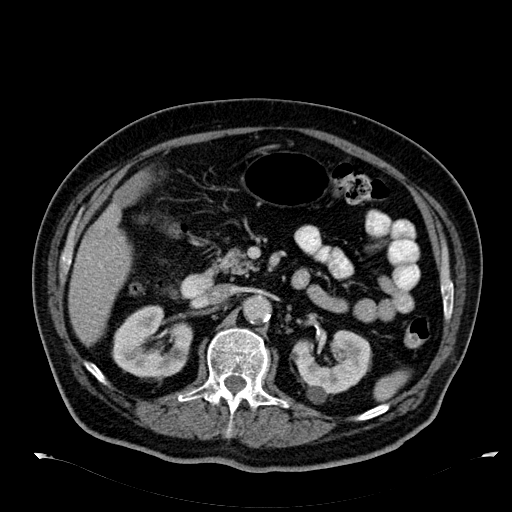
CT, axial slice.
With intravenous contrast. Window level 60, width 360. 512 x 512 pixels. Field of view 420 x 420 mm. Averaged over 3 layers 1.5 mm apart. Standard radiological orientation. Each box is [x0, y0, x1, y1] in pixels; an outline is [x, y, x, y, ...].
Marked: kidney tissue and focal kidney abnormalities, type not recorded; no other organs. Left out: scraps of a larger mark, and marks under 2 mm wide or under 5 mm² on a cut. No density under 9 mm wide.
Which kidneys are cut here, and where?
Right kidney tissue: in two parts, outline [149, 306, 161, 307, 163, 311, 163, 318, 156, 332, 145, 341, 143, 345, 145, 347, 145, 351, 158, 351, 161, 355, 167, 354, 169, 351, 172, 351, 172, 354, 176, 360, 186, 361, 184, 367, 177, 374, 170, 377, 137, 377, 134, 374, 124, 371, 121, 367, 119, 367, 115, 361, 115, 358, 113, 357, 113, 346, 115, 345, 115, 335, 117, 330, 135, 312] and outline [178, 323, 187, 323, 191, 328, 191, 332, 193, 333, 193, 339, 191, 340, 190, 350, 189, 349, 188, 350, 188, 355, 180, 349, 173, 348, 176, 344, 176, 339, 174, 338, 173, 328, 174, 325], cut through its middle third. Left kidney tissue: outline [339, 330, 346, 330, 347, 332, 354, 333, 367, 340, 369, 345, 371, 346, 371, 361, 369, 362, 368, 371, 363, 376, 360, 382, 355, 386, 352, 386, 350, 389, 341, 391, 340, 393, 329, 394, 327, 390, 322, 386, 308, 386, 302, 379, 296, 364, 299, 355, 294, 352, 294, 346, 297, 341, 310, 341, 312, 345, 311, 353, 318, 365, 320, 367, 332, 368, 343, 361, 340, 353, 338, 351, 335, 351, 332, 347, 333, 336].
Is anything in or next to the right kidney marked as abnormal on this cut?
Yes. The right kidney has a focal lesion of 13 x 10 mm, medial part, at [171, 347, 187, 361]; about 40 HU inside, lower than the kidney tissue beside it (about 110 HU).
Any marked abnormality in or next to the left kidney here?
Yes. Focal lesion of the left kidney, medial part, 8 x 6 mm, at [288, 351, 300, 361]. The left kidney has a focal lesion of 20 x 16 mm, posteromedial part, at [304, 384, 330, 406]; attenuation near 15 HU, near water density.